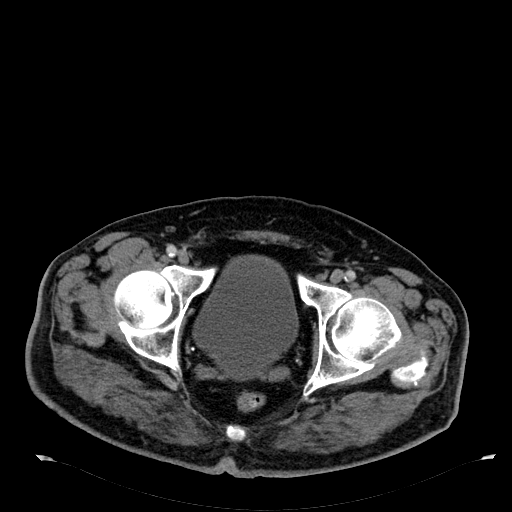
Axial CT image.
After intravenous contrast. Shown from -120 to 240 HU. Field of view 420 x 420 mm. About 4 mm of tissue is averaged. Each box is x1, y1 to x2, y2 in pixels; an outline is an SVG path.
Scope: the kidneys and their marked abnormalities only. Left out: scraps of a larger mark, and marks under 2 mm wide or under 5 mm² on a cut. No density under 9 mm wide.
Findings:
No kidney is on this slice, which lies roughly 19 cm below the level of the kidneys.